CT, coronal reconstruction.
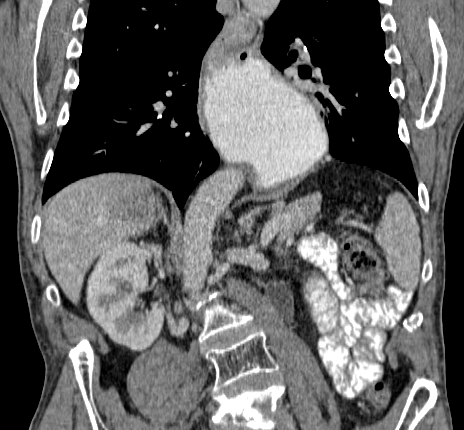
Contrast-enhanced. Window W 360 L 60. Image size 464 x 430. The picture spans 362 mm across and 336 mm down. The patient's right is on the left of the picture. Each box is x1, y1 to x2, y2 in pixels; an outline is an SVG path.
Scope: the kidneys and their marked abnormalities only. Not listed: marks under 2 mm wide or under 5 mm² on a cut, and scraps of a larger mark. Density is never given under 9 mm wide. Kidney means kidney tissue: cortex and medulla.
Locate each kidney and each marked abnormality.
Right kidney tissue: outline M122 244H134L138 246V248L147 257V284L144 287V290H139L137 292V310L142 312L146 309H150L153 305H161L164 308V322L162 324L161 332L155 342L143 351H132L119 344H116L96 324L90 312L88 311V281L95 269L98 260L106 252Z. The left kidney is not seen on this cut.
No lesion is recorded in the right kidney on this cut.